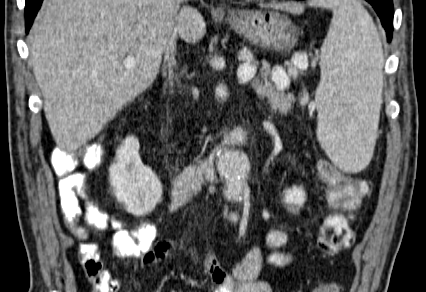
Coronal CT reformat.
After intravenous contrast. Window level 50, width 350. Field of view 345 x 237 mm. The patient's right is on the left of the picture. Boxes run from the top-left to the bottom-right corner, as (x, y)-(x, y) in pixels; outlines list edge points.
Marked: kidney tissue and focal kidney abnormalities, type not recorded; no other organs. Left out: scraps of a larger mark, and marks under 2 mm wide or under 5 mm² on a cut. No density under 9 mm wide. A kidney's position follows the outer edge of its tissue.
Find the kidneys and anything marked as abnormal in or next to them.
Right kidney (107, 135)-(165, 219). Left kidney (280, 183)-(308, 215).
The left kidney shows no marked focal abnormality here.